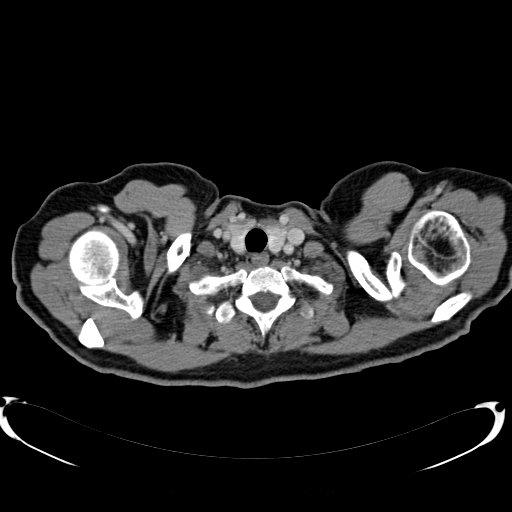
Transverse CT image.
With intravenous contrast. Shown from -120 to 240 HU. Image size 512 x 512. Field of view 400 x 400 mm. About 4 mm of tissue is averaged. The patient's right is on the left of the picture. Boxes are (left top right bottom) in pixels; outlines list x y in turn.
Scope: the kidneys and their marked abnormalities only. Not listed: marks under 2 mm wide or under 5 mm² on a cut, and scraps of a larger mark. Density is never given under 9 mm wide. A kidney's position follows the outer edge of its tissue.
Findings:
This slice is about 24 cm above the level of the kidneys and shows no kidney.